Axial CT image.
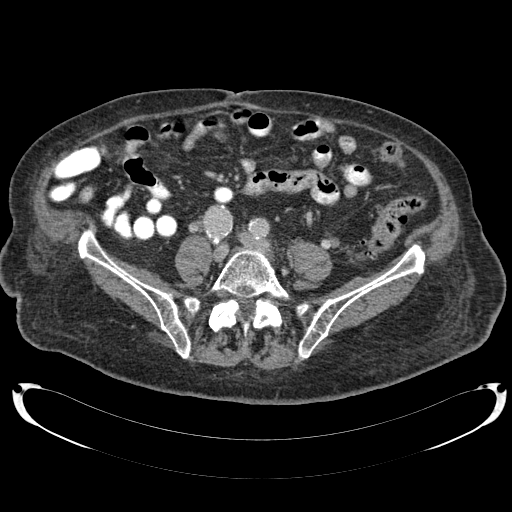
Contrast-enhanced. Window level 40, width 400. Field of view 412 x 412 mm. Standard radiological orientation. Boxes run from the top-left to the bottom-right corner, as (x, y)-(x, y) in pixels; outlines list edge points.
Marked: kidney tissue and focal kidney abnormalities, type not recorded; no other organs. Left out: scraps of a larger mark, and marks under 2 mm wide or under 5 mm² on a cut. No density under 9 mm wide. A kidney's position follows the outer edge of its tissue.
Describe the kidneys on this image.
No kidney is on this slice, which lies about 4 cm below the level of the kidneys.